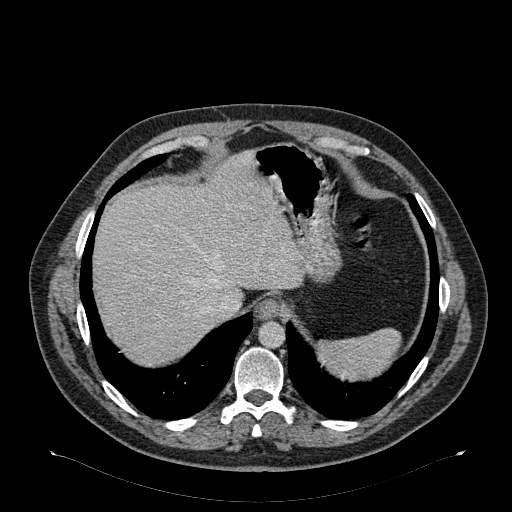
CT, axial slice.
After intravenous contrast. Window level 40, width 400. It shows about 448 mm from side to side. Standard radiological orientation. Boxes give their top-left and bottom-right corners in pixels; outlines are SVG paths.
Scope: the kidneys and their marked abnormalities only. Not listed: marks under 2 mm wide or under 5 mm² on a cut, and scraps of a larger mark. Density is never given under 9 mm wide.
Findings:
The slice lies above the level of the kidneys, by roughly 5 cm; no kidney tissue is cut.